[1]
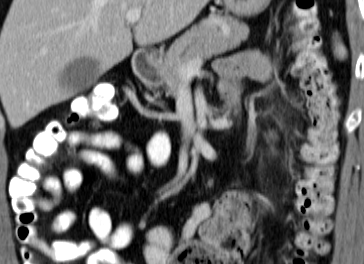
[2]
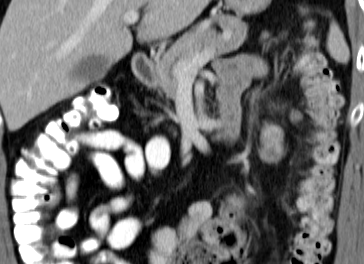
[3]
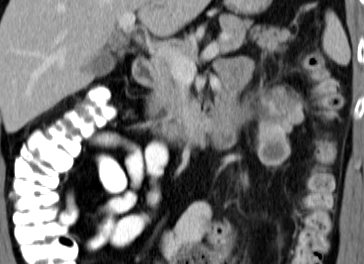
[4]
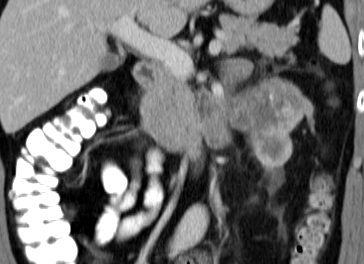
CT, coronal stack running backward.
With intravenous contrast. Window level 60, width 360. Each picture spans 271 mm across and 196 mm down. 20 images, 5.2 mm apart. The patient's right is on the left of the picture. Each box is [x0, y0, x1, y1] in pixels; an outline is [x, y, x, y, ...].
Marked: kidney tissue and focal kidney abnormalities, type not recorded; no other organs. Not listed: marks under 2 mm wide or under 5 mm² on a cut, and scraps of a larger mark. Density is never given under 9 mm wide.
A lesion on the left continues beyond image 4.
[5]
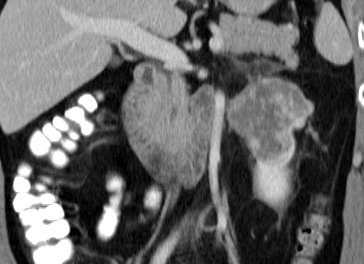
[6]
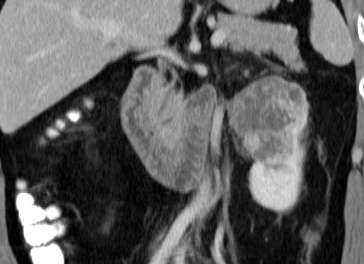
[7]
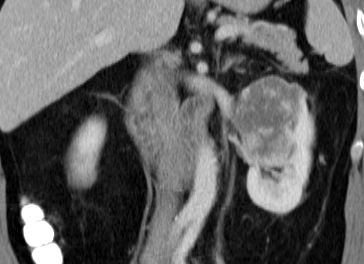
The left kidney comes into view on image 5. Right kidney: first seen on image 7. On image 7, right kidney [70, 118, 105, 186] and left kidney outline [304, 110, 308, 111, 309, 118, 314, 126, 314, 133, 310, 168, 306, 179, 306, 183, 302, 190, 302, 197, 291, 213, 273, 214, 260, 207, 251, 198, 248, 192, 247, 177, 249, 165, 243, 157, 243, 150, 237, 136, 239, 135, 243, 142, 247, 150, 247, 154, 252, 158, 257, 165, 263, 168, 265, 173, 268, 173, 275, 169, 278, 175, 279, 176, 281, 174, 281, 168, 287, 164, 288, 157, 295, 147, 295, 144, 290, 137, 297, 132, 297, 129, 301, 123, 300, 116, 304, 113]. The left kidney shows a lesion that goes on past image 7.
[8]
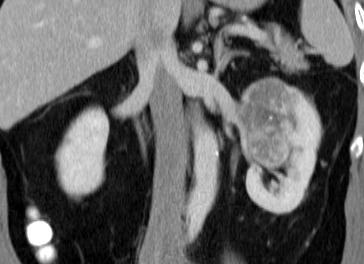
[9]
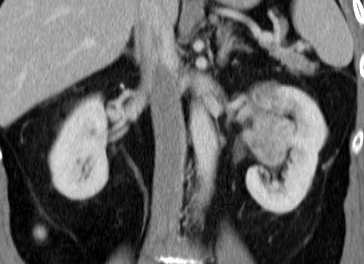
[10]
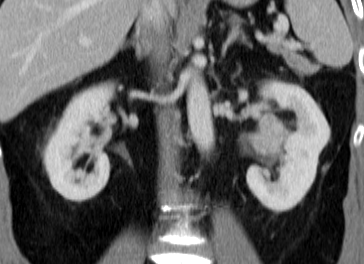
On image 10, right kidney [42, 81, 116, 204] and left kidney outline [272, 82, 281, 82, 288, 85, 300, 87, 308, 93, 325, 115, 331, 134, 324, 151, 319, 157, 314, 183, 296, 206, 283, 213, 276, 213, 265, 206, 254, 195, 247, 183, 247, 172, 251, 166, 256, 166, 268, 172, 270, 174, 271, 181, 277, 180, 278, 168, 279, 166, 285, 164, 285, 156, 283, 149, 285, 132, 292, 130, 293, 127, 297, 125, 297, 118, 293, 111, 289, 111, 287, 108, 281, 107, 275, 104, 273, 101, 270, 101, 266, 98, 263, 87, 268, 83]. A lesion on the left continues beyond image 10.
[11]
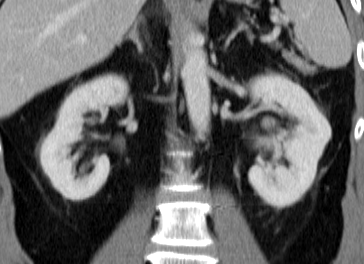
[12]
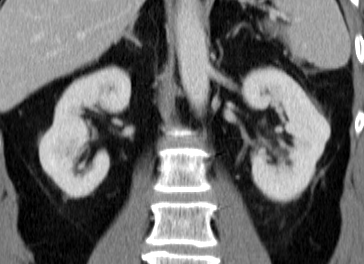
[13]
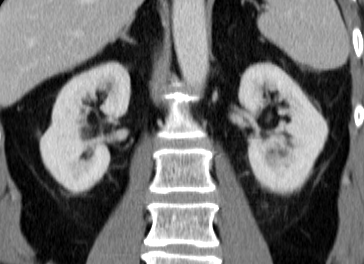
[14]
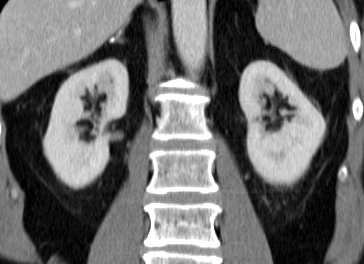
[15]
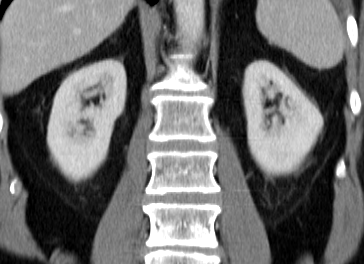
Image 11: right kidney [39, 73, 129, 203] and left kidney outline [263, 75, 280, 75, 302, 87, 310, 95, 319, 110, 326, 117, 332, 131, 332, 137, 329, 140, 317, 164, 314, 181, 309, 190, 291, 205, 285, 207, 275, 207, 260, 197, 251, 184, 250, 180, 250, 169, 256, 163, 257, 160, 264, 162, 267, 166, 272, 168, 278, 165, 289, 164, 286, 153, 286, 143, 281, 137, 277, 135, 277, 132, 289, 131, 289, 125, 294, 119, 289, 116, 284, 108, 278, 103, 260, 102, 251, 96, 252, 83]. 69 x 61 mm lesion of the left kidney, anterior part, from the lower pole to the upper pole, seen from image 2 to 11; on image 6 it is at outline [267, 76, 278, 76, 292, 83, 297, 83, 304, 90, 306, 100, 309, 103, 309, 112, 305, 119, 306, 123, 295, 134, 293, 137, 296, 140, 295, 149, 288, 163, 284, 167, 267, 167, 264, 165, 254, 165, 252, 159, 245, 149, 243, 142, 230, 127, 229, 117, 227, 115, 227, 107, 225, 104, 225, 101, 234, 99, 237, 93, 239, 93, 248, 84, 259, 77]; mean about 65 HU, lower than the kidney tissue beside it (about 145 HU).
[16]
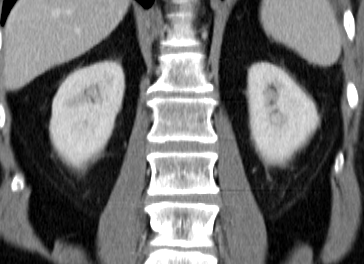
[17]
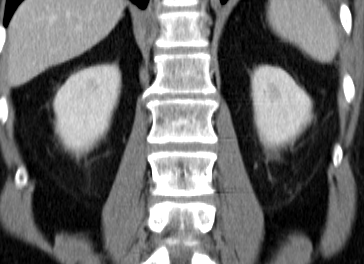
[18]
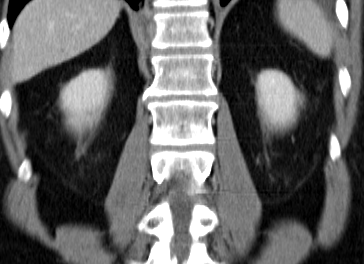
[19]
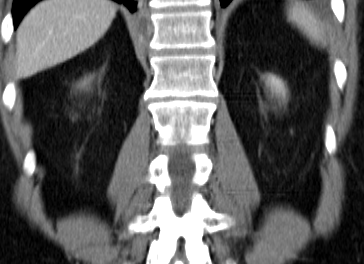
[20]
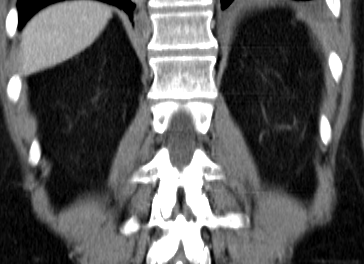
Images 16 to 20: no lesion recorded. Right kidney: last seen on image 18. The left kidney ends on image 19.
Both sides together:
Right kidney: about 11.5 cm long, about 160 mL of kidney tissue, no marked lesions.
Left kidney: about 12.5 cm long, about 180 mL of kidney tissue, one marked lesion.